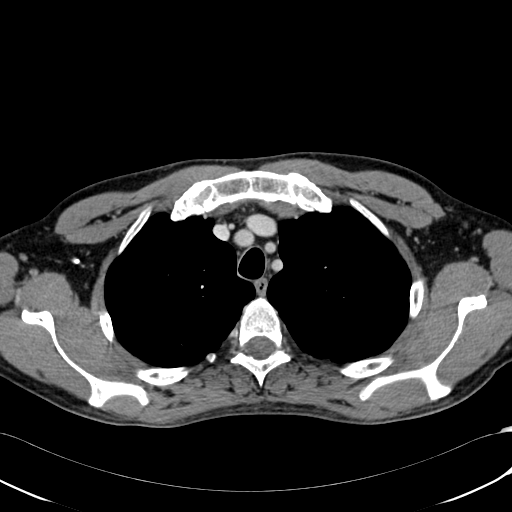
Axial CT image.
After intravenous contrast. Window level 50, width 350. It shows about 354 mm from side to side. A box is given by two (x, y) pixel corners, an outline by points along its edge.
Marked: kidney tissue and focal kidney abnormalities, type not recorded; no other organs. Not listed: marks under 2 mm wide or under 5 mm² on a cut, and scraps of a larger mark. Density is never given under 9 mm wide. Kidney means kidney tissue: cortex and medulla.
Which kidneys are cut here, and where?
The slice lies above the level of the kidneys, by roughly 25 cm; no kidney tissue is cut.
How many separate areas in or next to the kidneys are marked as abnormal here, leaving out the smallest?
None.